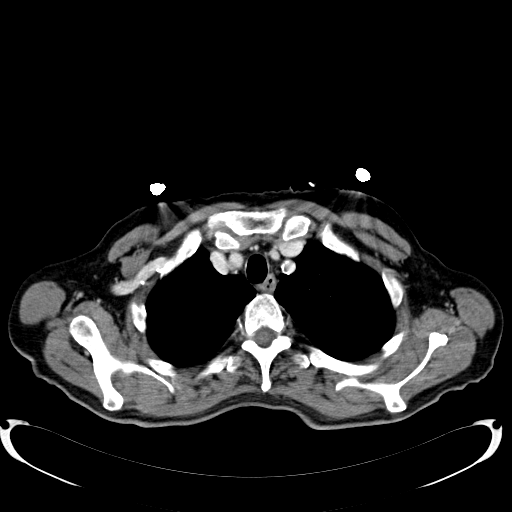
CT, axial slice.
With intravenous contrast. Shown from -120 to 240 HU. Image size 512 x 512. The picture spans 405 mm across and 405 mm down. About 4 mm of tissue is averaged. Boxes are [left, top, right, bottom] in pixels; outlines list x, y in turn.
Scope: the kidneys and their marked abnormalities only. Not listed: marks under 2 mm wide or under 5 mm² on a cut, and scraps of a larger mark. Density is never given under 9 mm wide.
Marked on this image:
The slice lies above the level of the kidney, by roughly 25 cm; no kidney tissue is cut.